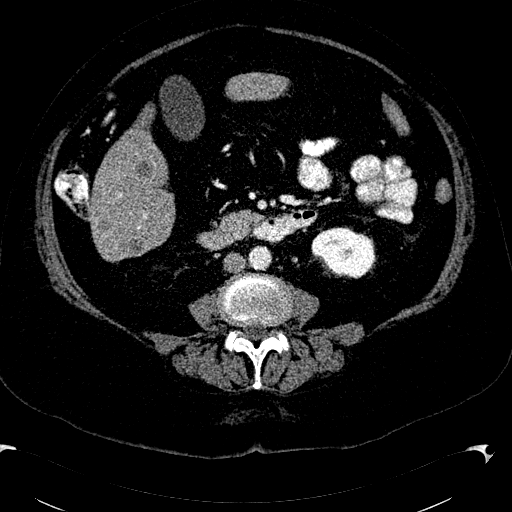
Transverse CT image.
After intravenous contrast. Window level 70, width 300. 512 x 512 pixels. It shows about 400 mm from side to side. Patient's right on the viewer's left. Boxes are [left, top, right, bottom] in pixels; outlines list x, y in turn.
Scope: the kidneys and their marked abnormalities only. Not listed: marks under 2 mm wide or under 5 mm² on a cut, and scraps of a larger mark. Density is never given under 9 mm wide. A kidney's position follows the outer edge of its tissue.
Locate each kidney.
The right kidney ends at about this level. Left kidney tissue: [310, 226, 377, 278]; the slice crosses its lower pole.
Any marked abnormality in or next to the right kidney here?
No.
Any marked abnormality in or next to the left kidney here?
No. The left kidney shows no marked focal abnormality here.